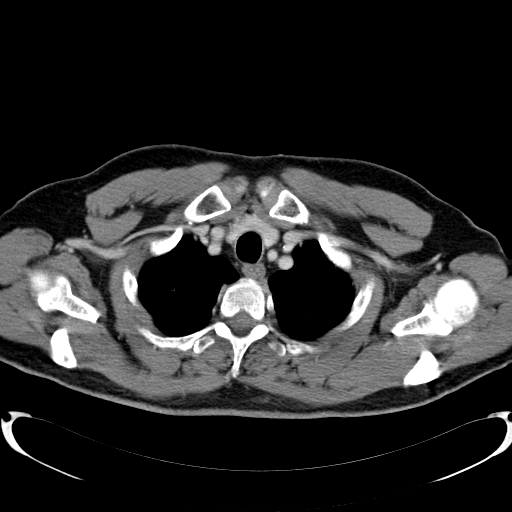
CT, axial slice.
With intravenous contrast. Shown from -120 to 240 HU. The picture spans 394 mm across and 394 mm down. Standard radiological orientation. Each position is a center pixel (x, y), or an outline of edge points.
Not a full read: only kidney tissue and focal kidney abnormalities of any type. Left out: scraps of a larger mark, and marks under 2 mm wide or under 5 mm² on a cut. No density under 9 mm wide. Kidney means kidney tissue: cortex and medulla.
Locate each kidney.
The slice lies above the level of the kidneys, by about 24 cm; no kidney tissue is cut.
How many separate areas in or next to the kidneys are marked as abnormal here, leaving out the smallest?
None.